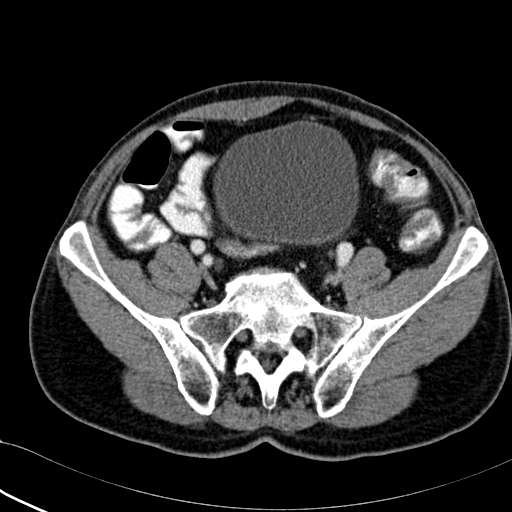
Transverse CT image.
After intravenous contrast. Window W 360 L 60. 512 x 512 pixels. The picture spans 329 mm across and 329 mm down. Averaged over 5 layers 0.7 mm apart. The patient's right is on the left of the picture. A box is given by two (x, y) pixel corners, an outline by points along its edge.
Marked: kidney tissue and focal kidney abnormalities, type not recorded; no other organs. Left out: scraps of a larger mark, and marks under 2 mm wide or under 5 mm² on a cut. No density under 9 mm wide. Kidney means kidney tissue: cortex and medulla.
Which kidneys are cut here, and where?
No kidney is on this slice, which lies roughly 8 cm below the level of the kidney.
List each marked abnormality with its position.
None.